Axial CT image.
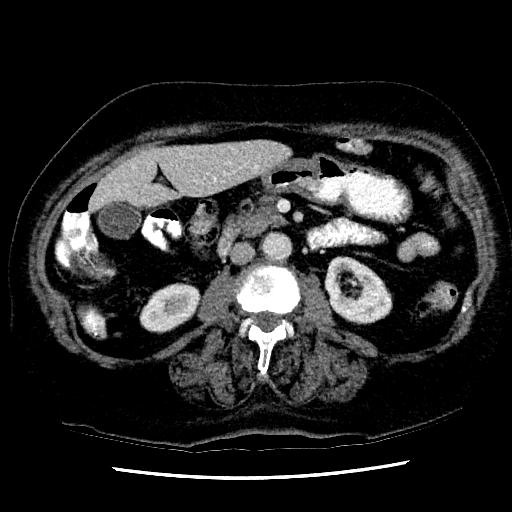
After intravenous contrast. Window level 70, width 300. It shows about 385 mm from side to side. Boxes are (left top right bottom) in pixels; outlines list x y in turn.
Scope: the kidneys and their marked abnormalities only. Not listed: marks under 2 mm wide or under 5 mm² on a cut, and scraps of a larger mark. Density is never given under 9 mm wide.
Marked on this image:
The right renal parenchyma is at (139 282 201 334), cut through its lower pole. Left kidney (323 255 395 326).
No focal abnormality is marked in either kidney on this image.